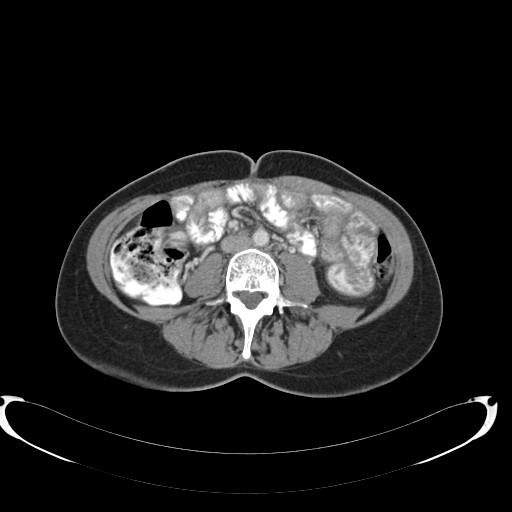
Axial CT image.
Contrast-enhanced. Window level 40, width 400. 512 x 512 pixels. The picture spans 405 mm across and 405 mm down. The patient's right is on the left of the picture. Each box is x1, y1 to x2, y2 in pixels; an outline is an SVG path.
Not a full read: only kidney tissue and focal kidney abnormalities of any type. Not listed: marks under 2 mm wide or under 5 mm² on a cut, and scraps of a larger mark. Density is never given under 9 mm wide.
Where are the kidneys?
No kidney is on this slice, which lies less than 3 cm below the level of the kidney.
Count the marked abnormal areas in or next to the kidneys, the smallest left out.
None.